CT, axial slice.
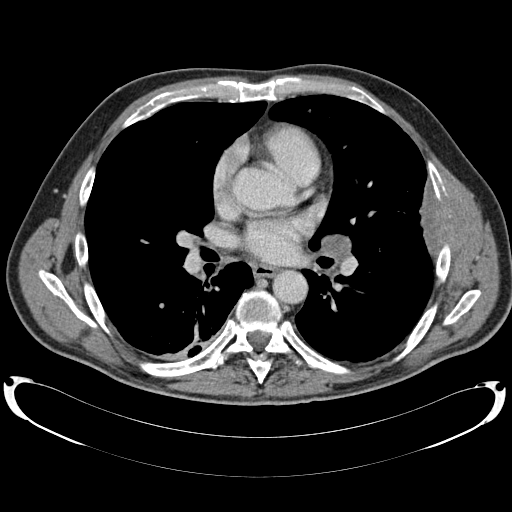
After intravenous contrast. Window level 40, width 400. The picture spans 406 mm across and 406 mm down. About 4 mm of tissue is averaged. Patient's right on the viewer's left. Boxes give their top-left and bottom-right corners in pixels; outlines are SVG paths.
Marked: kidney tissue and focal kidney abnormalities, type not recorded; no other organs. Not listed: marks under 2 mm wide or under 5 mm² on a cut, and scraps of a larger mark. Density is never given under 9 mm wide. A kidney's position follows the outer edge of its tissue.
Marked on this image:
No kidney is on this slice, which lies about 13 cm above the level of the kidneys.